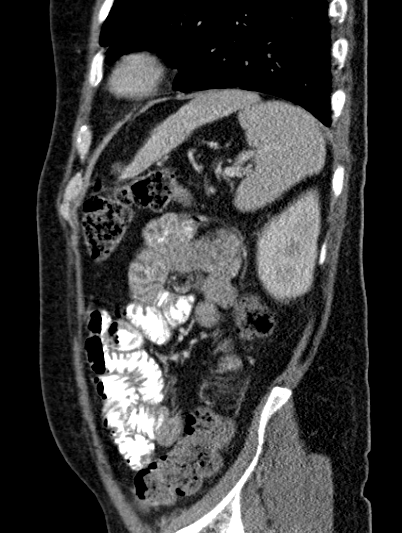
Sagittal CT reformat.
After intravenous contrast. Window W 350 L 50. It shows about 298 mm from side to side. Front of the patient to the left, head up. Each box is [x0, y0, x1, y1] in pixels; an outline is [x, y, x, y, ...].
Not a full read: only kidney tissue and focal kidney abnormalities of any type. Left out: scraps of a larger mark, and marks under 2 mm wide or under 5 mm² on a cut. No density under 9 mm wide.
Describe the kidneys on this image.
Left kidney [253, 191, 323, 303].
No abnormality is recorded in the left kidney on this cut.